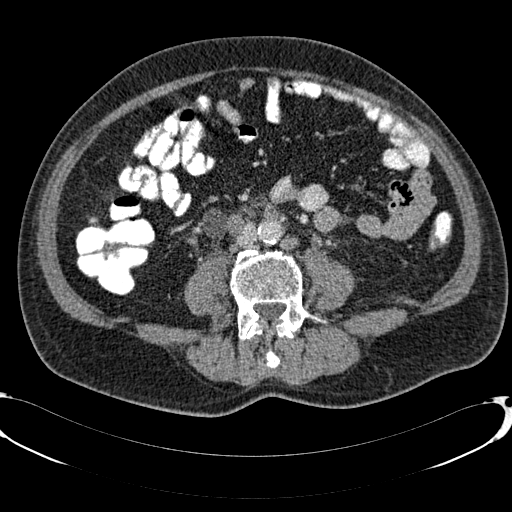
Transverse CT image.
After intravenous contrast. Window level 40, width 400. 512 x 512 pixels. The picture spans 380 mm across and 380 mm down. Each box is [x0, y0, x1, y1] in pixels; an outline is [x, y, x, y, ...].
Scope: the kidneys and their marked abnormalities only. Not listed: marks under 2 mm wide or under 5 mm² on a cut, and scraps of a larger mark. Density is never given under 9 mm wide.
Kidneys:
This slice is less than 3 cm below the level of the kidneys and shows no kidney.